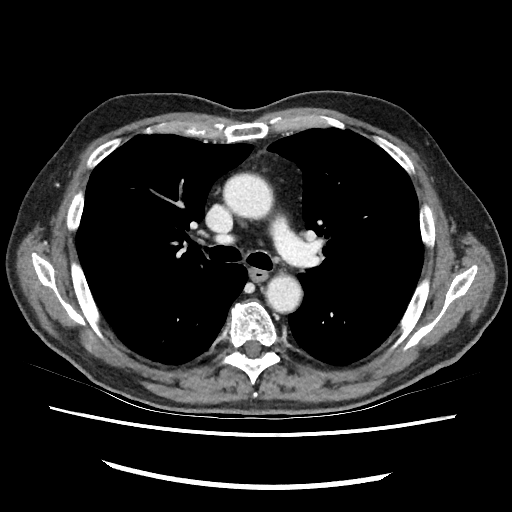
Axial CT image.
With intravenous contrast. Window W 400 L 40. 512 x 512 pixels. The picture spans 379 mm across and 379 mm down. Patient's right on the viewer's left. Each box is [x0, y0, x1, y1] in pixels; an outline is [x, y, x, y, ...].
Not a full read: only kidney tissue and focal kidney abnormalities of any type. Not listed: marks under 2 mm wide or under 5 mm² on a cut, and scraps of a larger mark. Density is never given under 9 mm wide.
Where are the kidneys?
The slice lies above the level of the kidneys, by roughly 18 cm; no kidney tissue is cut.
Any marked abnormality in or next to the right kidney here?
No.
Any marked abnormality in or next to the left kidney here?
No.